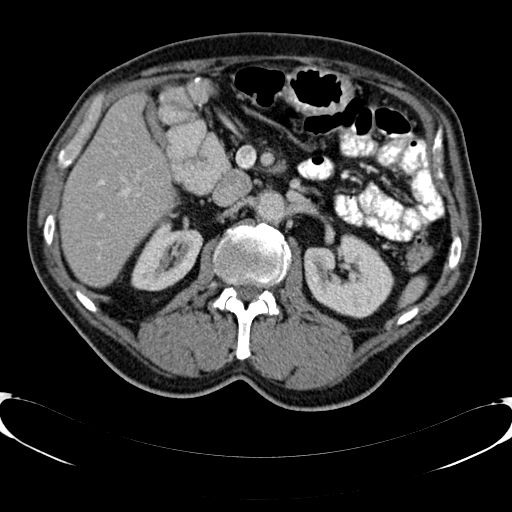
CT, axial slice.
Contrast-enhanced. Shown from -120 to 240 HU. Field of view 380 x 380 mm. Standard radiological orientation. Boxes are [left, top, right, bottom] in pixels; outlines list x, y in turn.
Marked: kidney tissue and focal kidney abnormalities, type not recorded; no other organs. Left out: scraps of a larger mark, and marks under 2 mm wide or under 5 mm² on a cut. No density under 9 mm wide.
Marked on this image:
Right kidney tissue: [130, 223, 205, 293], at the level of its upper pole. The left renal parenchyma is at [303, 234, 395, 319].
No focal abnormality is marked in either kidney on this image.